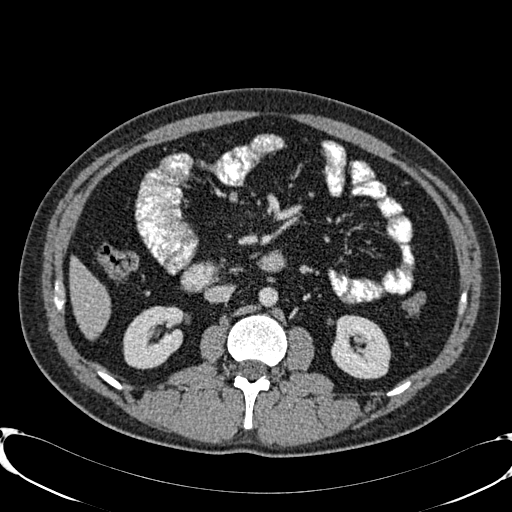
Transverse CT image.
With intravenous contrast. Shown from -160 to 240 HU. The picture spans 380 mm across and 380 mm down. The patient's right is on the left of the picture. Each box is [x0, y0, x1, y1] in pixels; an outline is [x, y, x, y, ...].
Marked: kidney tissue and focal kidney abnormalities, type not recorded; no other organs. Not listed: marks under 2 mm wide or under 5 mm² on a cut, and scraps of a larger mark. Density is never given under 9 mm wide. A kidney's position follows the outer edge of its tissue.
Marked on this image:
Right kidney tissue: [122, 305, 184, 370]. Left kidney [330, 313, 392, 381].
No focal abnormality is marked in either kidney on this image.